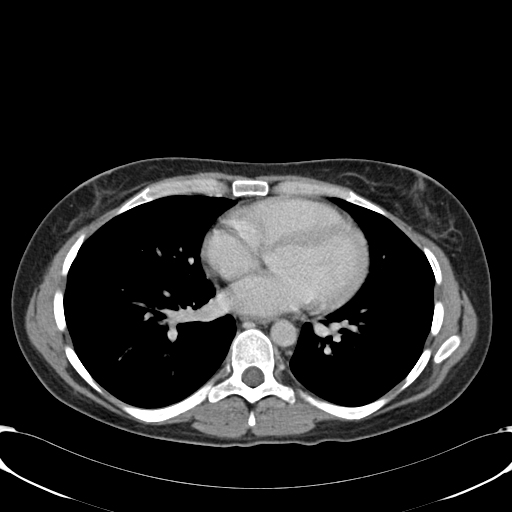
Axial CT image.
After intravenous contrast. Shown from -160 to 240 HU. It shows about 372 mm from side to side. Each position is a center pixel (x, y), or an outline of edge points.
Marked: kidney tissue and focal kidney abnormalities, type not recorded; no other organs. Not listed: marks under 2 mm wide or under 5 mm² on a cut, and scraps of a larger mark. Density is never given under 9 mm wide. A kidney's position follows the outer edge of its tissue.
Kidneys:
This slice is roughly 8 cm above the level of the kidneys and shows no kidney.